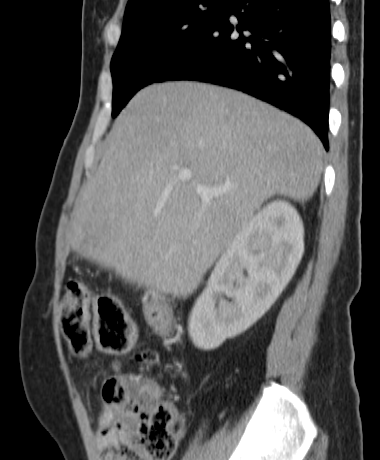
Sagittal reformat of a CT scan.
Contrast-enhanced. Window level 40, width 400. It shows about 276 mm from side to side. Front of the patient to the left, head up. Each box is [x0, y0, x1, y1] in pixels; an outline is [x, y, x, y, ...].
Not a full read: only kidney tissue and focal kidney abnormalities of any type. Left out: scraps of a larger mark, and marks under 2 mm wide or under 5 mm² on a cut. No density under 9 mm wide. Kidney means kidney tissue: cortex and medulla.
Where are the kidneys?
Right kidney tissue: outline [271, 200, 284, 200, 292, 204, 296, 207, 295, 209, 305, 224, 304, 254, 297, 266, 297, 270, 293, 275, 288, 286, 264, 316, 254, 326, 243, 334, 233, 339, 228, 339, 217, 349, 213, 349, 210, 351, 201, 351, 192, 344, 187, 330, 191, 311, 199, 295, 206, 288, 211, 277, 211, 272, 224, 253, 229, 242, 245, 226, 252, 216, 267, 202].
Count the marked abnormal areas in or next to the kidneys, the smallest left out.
None.
No focal abnormality is marked in the right kidney on this image.